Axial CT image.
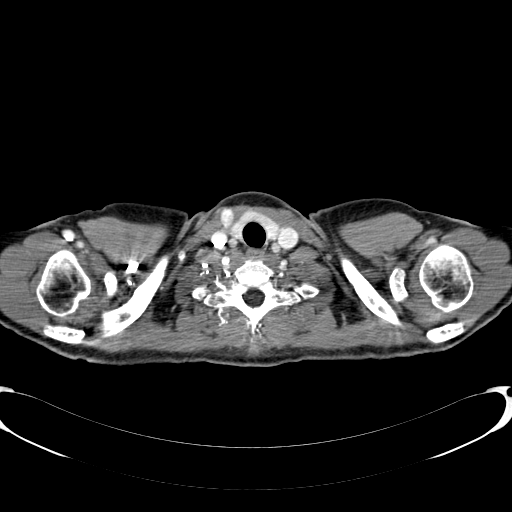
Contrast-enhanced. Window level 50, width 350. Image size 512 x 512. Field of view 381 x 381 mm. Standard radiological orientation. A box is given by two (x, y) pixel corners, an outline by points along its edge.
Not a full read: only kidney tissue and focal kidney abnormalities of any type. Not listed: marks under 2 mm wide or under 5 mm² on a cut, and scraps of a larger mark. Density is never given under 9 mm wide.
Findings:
No kidney is on this slice, which lies roughly 26 cm above the level of the kidneys.